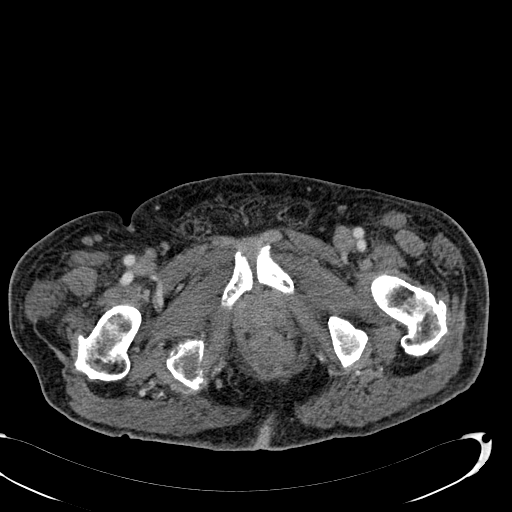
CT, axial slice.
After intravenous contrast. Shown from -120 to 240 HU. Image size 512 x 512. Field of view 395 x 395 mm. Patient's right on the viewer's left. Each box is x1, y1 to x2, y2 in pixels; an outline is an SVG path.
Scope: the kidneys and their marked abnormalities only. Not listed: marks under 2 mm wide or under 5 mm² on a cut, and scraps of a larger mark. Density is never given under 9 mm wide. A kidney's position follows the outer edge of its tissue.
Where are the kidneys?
This slice is roughly 16 cm below the level of the kidneys and shows no kidney.
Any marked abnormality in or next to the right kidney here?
No.
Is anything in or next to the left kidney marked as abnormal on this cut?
No.